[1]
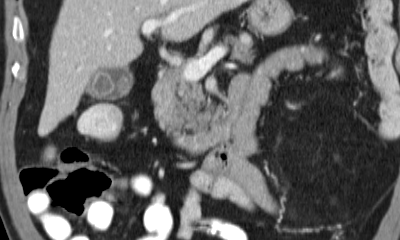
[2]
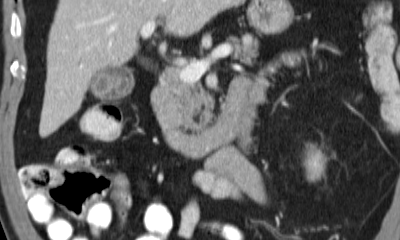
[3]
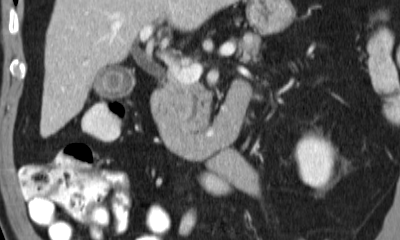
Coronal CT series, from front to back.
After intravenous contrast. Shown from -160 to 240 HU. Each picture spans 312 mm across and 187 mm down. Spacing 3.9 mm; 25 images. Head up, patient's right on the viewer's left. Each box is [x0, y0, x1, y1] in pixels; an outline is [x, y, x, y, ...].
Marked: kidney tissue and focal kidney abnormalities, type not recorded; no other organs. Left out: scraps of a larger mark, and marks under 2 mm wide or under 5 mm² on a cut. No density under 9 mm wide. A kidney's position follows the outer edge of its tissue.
The left kidney comes into view on image 2.
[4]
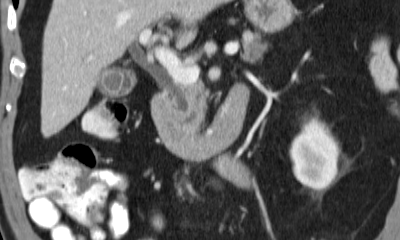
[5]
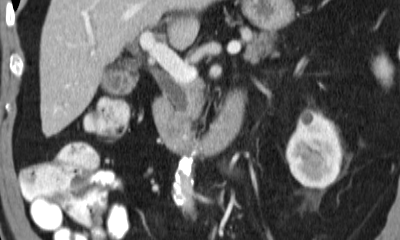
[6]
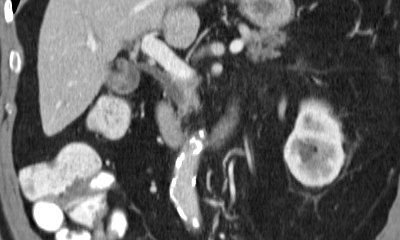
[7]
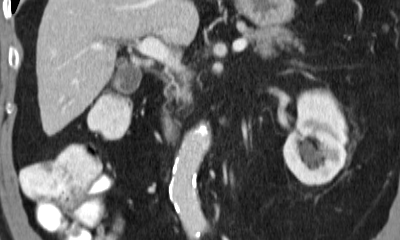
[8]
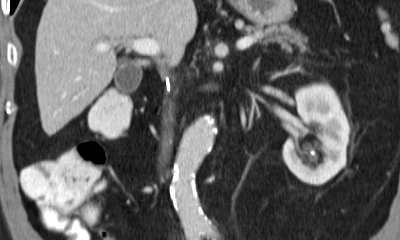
Image 4: left kidney [289, 112, 340, 193]. Lesion of the left kidney, anterior interpolar region, 1.0 x 0.8 cm, on images 4 to 5, widest on image 5 at [300, 110, 313, 125].
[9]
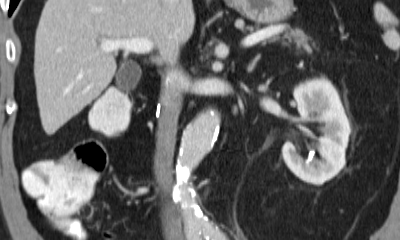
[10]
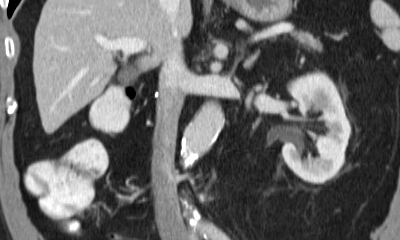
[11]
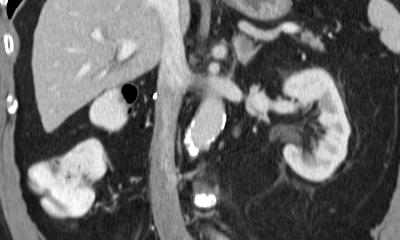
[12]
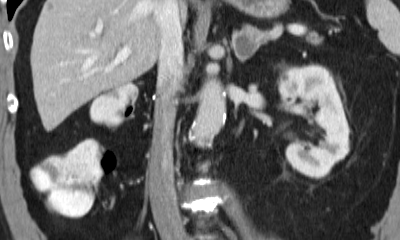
On image 12, left kidney [277, 63, 352, 180]. Lesion of the left kidney, anteromedial upper pole, 0.5 x 0.5 cm, seen on image 12, [280, 74, 288, 82].
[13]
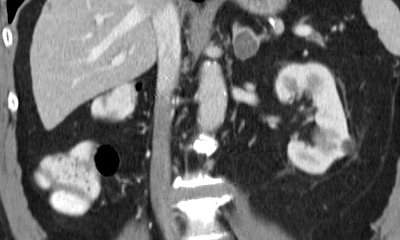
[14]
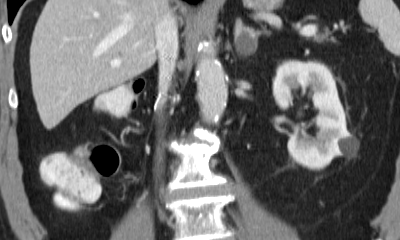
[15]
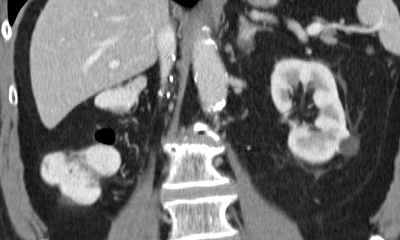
On image 14, left kidney outline [286, 61, 318, 61, 325, 65, 333, 74, 335, 84, 337, 86, 339, 99, 341, 101, 343, 110, 346, 115, 347, 129, 350, 134, 345, 138, 341, 138, 338, 141, 339, 148, 342, 155, 334, 158, 324, 168, 311, 169, 306, 167, 296, 162, 290, 154, 288, 142, 290, 135, 294, 131, 300, 131, 313, 138, 317, 133, 319, 128, 317, 124, 318, 111, 315, 107, 312, 98, 313, 93, 308, 87, 299, 87, 295, 89, 292, 93, 292, 103, 287, 109, 280, 108, 275, 101, 273, 92, 274, 78, 278, 67, 283, 62]. A lesion on the left continues beyond image 15.
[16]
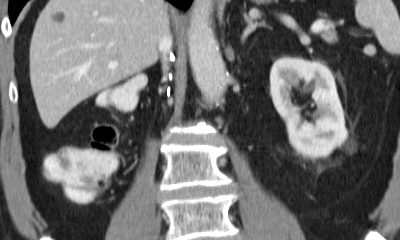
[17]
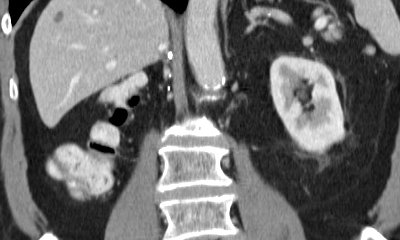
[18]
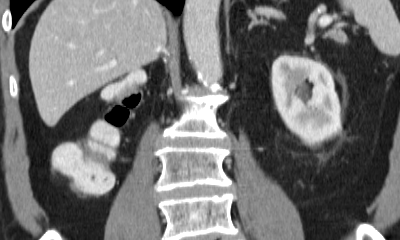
Image 17: left kidney [268, 54, 346, 154]. Lesion of the left kidney, posterolateral part, at the junction of the lower pole and interpolar region, 1.9 x 1.7 cm, on images 13 to 16, widest on image 14 at [336, 133, 361, 158]; attenuation near -5 HU, near water density.
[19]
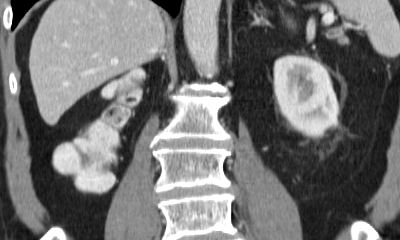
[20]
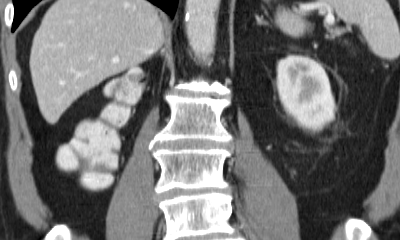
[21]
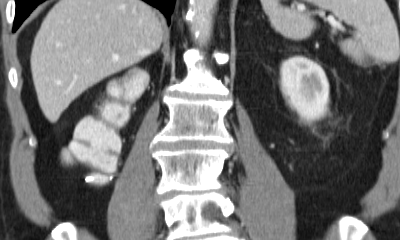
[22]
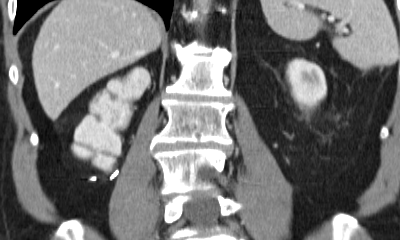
On image 22, left kidney [285, 56, 328, 111]. Images 19 to 22: no lesion recorded.
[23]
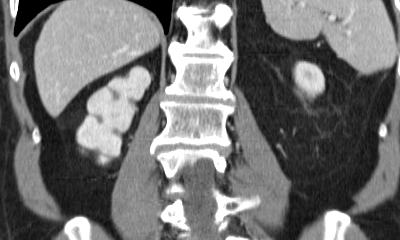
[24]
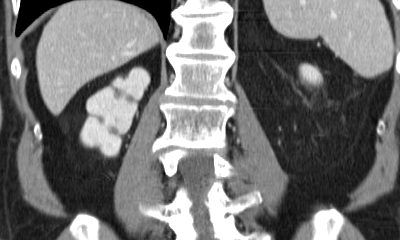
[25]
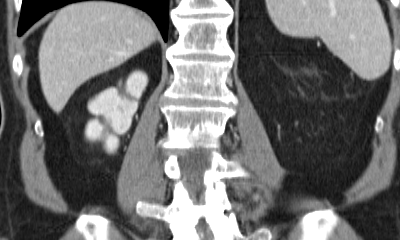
On image 23, left kidney [292, 59, 327, 98]. No lesion is marked on images 23 to 25. The left kidney ends on image 24.
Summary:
There is no right kidney.
The left kidney measures about 12.5 cm from pole to pole (tissue volume about 180 mL), with three marked lesions.